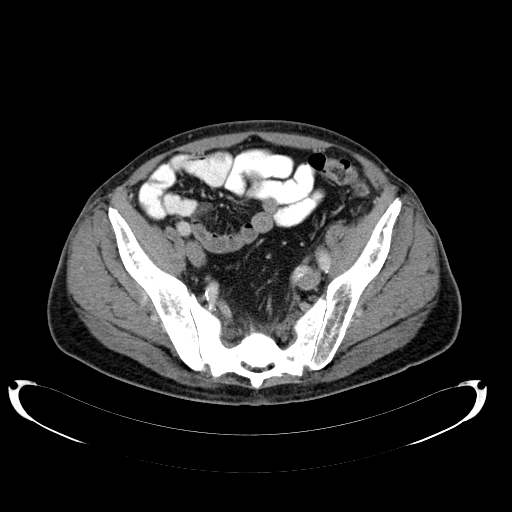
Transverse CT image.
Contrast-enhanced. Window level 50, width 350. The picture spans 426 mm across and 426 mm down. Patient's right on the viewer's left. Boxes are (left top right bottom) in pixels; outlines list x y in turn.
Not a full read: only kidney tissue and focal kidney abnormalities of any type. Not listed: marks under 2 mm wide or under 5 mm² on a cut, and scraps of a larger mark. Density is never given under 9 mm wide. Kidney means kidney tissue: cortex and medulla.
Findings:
The slice lies below the level of the kidneys, by roughly 9 cm; no kidney tissue is cut.